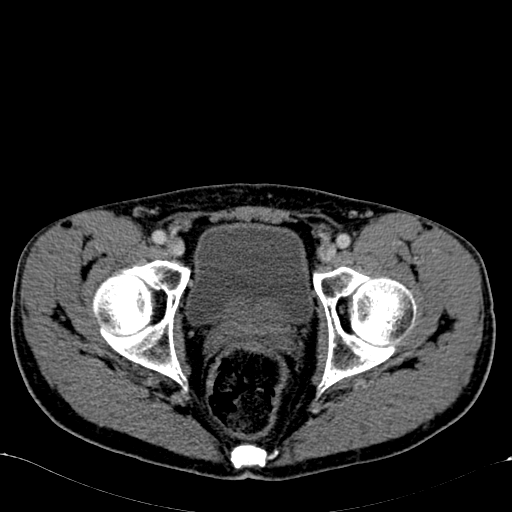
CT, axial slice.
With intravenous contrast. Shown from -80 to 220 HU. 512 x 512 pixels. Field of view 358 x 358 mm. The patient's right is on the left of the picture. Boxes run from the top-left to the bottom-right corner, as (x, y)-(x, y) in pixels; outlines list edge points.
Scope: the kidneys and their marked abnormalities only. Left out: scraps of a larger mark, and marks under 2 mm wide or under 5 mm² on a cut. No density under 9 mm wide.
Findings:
The slice lies below the level of the kidney, by roughly 16 cm; no kidney tissue is cut.